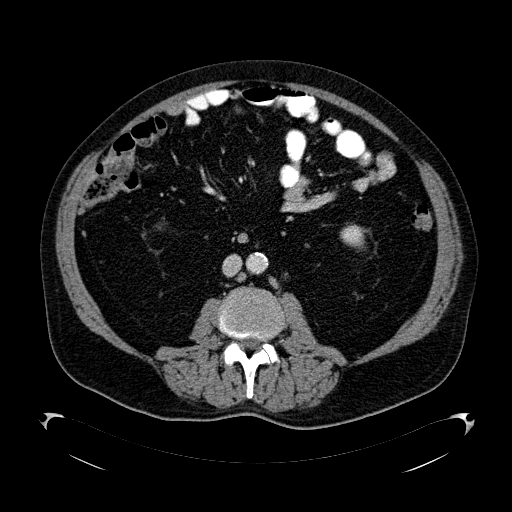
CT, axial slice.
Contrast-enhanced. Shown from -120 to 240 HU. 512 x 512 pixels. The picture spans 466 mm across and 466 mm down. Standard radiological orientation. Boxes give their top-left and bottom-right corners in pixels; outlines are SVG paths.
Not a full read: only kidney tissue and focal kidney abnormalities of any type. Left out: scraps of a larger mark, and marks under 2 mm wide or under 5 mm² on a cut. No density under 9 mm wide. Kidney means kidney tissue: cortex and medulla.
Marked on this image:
The right kidney ends at about this level. Left kidney tissue: outline M350 225H358L363 229L365 233V243L363 247L360 248L350 247L345 244L341 239L340 237L341 229Z.
The left kidney shows no marked abnormality here.